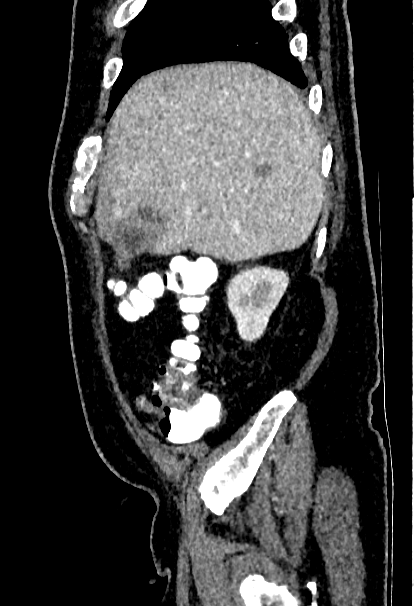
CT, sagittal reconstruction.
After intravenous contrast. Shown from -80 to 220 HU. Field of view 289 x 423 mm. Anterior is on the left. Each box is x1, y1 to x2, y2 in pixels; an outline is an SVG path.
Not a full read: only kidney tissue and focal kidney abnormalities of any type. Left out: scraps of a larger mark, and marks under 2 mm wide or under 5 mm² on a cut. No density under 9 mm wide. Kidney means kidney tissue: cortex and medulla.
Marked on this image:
Right kidney x1=226 y1=265 x2=291 y2=342.
No focal abnormality is recorded in the right kidney on this cut.